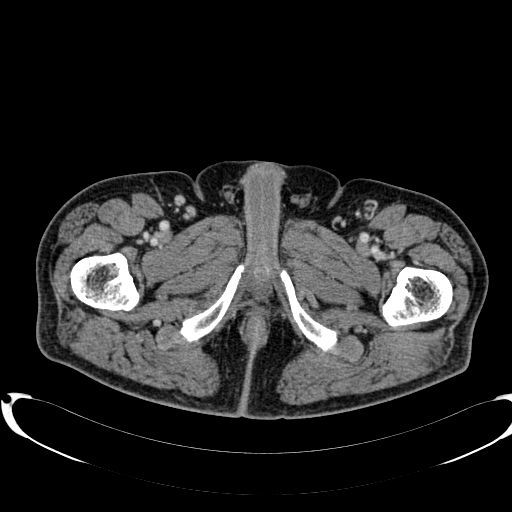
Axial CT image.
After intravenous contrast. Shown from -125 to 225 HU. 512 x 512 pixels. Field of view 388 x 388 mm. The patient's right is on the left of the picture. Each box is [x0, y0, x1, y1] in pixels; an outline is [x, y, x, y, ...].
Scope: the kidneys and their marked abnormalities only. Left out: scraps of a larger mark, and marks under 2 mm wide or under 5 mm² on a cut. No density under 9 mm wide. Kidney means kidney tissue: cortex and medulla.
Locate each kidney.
The slice lies below the level of the kidneys, by roughly 21 cm; no kidney tissue is cut.
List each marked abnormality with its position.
None.